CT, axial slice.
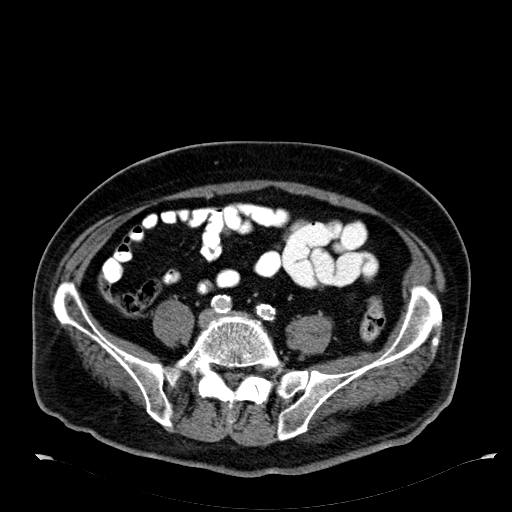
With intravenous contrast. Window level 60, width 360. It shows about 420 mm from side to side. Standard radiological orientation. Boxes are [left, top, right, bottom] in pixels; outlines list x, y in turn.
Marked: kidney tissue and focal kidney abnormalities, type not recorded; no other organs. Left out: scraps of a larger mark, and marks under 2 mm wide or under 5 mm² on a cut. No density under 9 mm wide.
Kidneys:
No kidney is on this slice, which lies about 8 cm below the level of the kidneys.